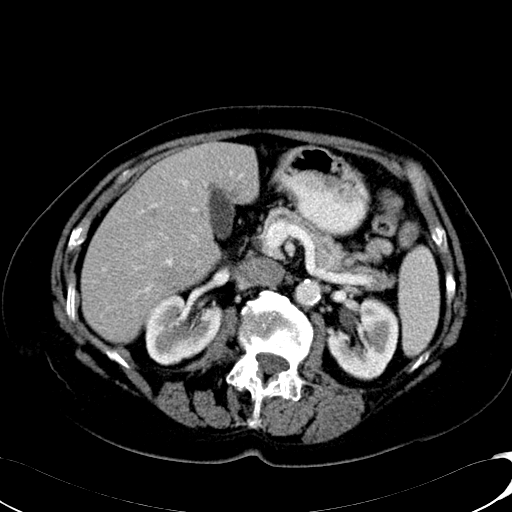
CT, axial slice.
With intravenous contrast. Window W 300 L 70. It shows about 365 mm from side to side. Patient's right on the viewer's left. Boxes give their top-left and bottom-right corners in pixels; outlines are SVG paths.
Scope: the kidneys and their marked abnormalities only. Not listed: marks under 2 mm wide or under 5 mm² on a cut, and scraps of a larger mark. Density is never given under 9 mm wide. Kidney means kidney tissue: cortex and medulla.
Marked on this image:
Right kidney tissue: outline M171 296L181 297L184 300L186 306V324L189 325L193 323L196 317L202 312V310L207 309L208 307H219L222 310V321L220 322L219 331L216 333L215 338L201 352L197 353L196 355L189 356L188 358H185L178 363H174L173 365H161L160 363L154 361L151 358L149 352L147 351V320L149 319L151 311L154 309V307Z. Left kidney tissue: outline M365 300H376L377 302L384 304L396 316L398 323V337L396 349L394 350L393 356L391 357L390 362L387 364L386 369L383 371L382 375L376 377L375 379H359L358 377L349 375L339 366L337 360L331 355L330 350L327 346L328 334L330 332L341 331L344 332L347 340L352 346L359 345L362 348L363 347L362 340L366 335L363 331L361 319V304Z, cut through its middle third.
No focal lesion is recorded in the left kidney on this cut.